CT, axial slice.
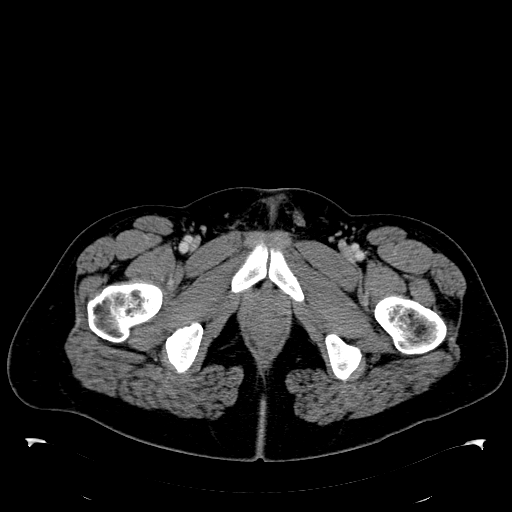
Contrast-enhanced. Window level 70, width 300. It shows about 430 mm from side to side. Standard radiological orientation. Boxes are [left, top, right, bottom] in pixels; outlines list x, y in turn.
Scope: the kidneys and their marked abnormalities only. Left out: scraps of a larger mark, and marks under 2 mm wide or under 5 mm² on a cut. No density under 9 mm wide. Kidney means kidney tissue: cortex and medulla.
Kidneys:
The slice lies below the level of the kidneys, by about 24 cm; no kidney tissue is cut.